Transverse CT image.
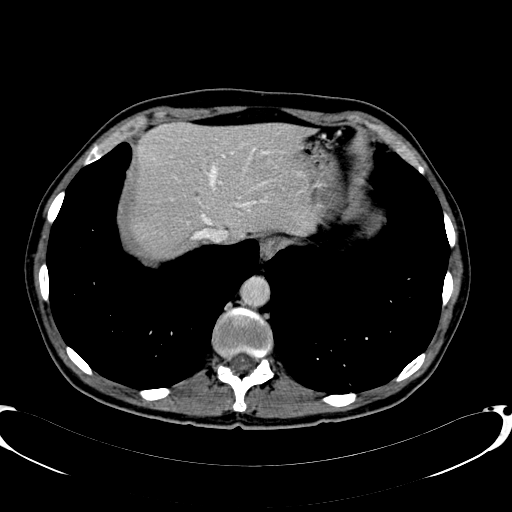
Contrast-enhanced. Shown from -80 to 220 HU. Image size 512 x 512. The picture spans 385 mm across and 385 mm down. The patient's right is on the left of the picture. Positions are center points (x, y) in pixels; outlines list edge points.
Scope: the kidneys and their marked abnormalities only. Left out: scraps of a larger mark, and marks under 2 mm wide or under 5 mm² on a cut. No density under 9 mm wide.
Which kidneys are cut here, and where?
No kidney is on this slice, which lies roughly 4 cm above the level of the kidneys.
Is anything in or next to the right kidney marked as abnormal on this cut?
No.
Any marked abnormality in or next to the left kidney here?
No.